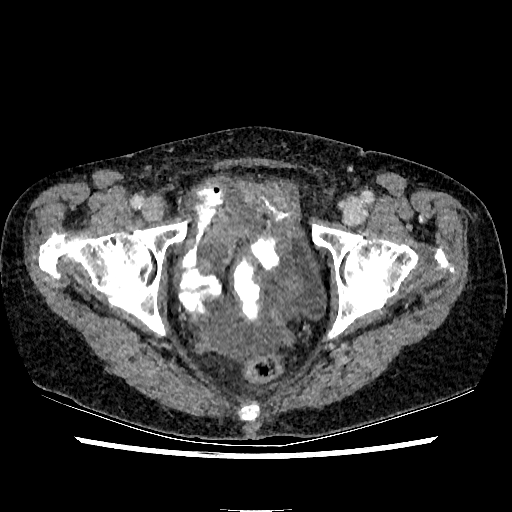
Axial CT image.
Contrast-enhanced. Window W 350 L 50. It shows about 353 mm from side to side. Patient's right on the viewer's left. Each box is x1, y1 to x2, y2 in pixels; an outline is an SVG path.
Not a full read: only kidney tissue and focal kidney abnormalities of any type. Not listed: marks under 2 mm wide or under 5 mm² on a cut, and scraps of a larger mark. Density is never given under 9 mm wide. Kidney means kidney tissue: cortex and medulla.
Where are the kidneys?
The slice lies below the level of the kidneys, by roughly 15 cm; no kidney tissue is cut.
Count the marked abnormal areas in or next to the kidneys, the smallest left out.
None.